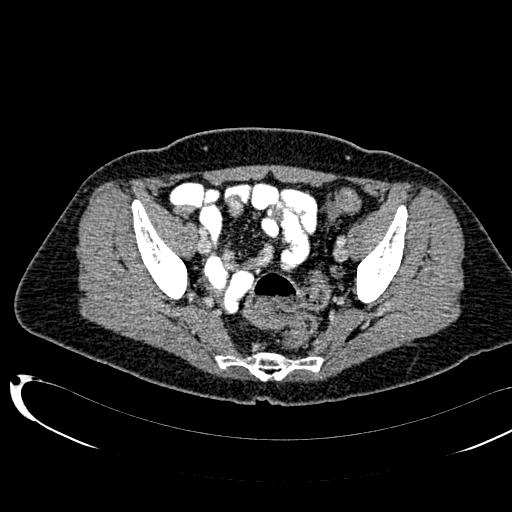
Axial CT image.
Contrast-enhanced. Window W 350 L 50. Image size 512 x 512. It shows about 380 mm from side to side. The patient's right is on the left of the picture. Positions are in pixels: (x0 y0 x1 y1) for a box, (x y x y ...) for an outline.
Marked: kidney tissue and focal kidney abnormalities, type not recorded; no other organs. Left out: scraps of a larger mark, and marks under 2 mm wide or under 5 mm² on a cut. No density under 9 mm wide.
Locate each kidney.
This slice is about 12 cm below the level of the kidneys and shows no kidney.
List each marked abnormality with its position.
None.